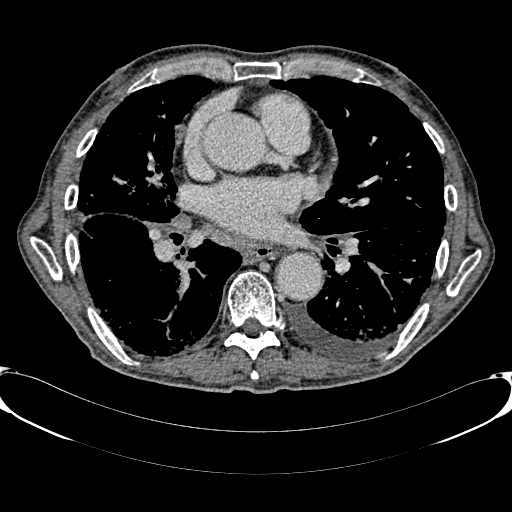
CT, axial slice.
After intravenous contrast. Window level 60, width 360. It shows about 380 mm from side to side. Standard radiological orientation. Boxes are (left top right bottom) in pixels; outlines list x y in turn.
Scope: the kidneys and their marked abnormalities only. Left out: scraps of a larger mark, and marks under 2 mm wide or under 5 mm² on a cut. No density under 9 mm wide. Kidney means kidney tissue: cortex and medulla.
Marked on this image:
No kidney is on this slice, which lies about 11 cm above the level of the kidneys.